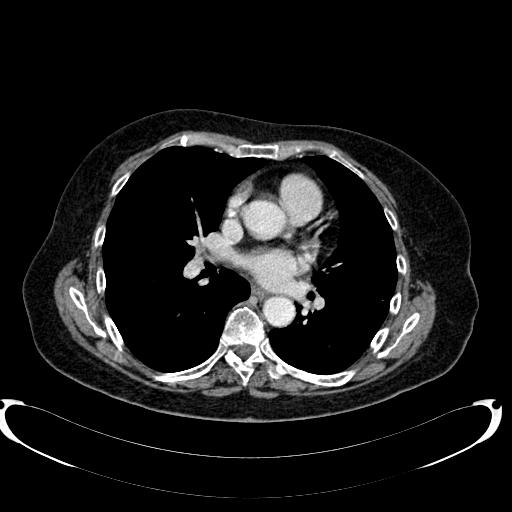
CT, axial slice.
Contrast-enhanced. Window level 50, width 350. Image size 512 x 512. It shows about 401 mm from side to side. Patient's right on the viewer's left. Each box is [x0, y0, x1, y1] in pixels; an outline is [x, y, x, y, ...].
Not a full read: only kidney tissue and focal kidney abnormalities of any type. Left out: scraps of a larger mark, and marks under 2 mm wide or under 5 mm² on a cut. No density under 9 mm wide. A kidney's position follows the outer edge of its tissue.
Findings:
This slice is about 12 cm above the level of the kidneys and shows no kidney.